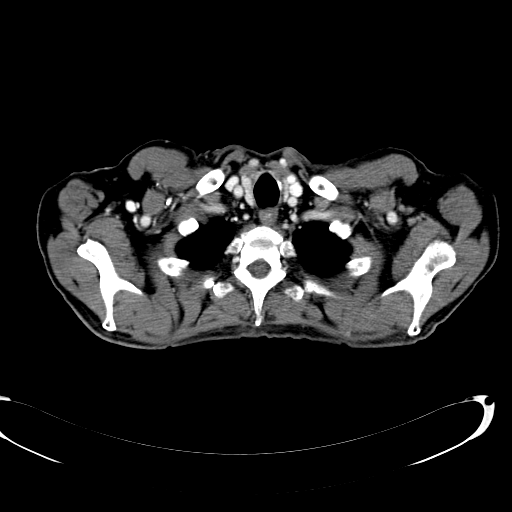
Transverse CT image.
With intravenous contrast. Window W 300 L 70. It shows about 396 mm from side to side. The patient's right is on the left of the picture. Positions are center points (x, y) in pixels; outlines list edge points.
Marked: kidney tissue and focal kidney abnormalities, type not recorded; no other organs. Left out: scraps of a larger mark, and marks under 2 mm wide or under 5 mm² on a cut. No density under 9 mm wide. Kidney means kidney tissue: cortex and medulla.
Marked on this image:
This slice is about 26 cm above the level of the kidney and shows no kidney.